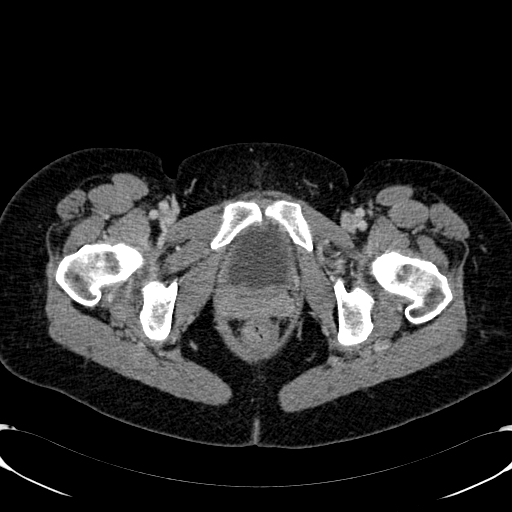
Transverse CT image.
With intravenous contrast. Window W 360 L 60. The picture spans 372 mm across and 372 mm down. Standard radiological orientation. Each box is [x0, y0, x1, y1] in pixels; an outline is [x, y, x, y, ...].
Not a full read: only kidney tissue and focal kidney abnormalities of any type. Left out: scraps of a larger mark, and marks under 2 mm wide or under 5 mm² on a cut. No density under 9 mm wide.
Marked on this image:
No kidney is on this slice, which lies roughly 17 cm below the level of the kidneys.